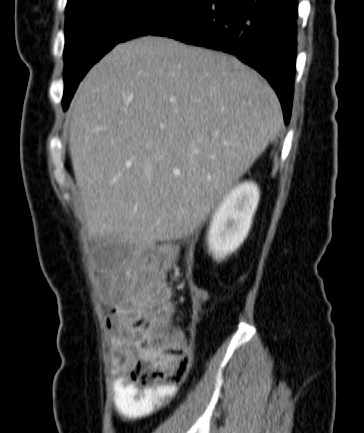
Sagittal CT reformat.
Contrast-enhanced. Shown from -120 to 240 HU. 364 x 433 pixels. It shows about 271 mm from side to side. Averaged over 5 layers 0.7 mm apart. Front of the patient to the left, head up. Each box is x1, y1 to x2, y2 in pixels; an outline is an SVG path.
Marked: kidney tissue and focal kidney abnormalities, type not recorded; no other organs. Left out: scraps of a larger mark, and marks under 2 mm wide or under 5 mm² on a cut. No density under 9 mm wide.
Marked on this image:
Right kidney tissue: outline M244 181L255 182L259 186L260 190L259 205L253 218L251 229L244 242L235 252L222 260H216L209 253L206 245V234L208 232L210 218L225 194L234 185Z.
The right kidney shows no marked lesion here.